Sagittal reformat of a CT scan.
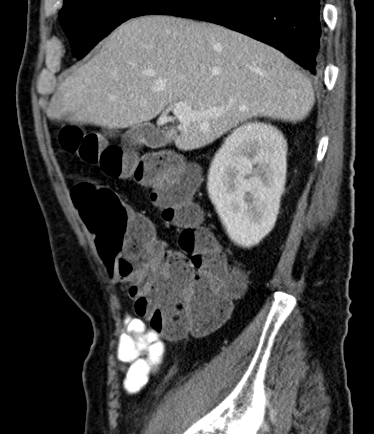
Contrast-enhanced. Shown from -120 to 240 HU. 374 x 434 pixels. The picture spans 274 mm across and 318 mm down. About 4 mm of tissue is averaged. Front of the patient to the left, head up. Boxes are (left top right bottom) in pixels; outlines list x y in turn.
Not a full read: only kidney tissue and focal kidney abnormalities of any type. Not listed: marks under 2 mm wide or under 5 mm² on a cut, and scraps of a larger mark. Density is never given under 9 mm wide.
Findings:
The right renal parenchyma is at (205 120 289 249).
No focal abnormality is marked in the right kidney on this image.